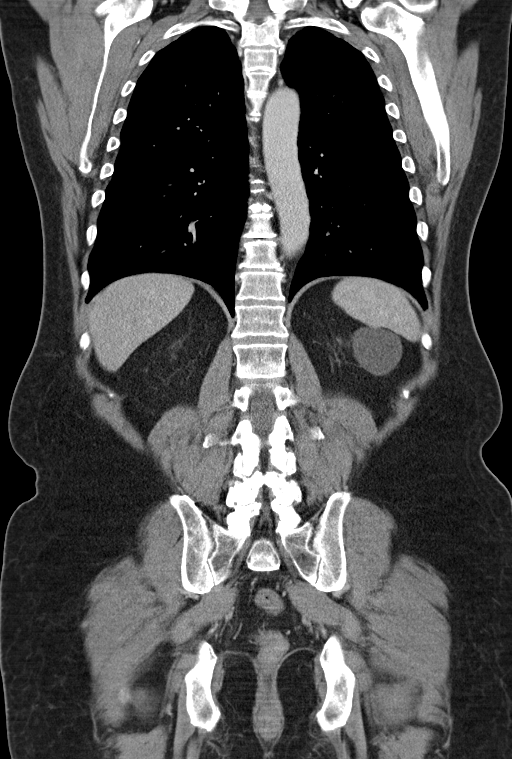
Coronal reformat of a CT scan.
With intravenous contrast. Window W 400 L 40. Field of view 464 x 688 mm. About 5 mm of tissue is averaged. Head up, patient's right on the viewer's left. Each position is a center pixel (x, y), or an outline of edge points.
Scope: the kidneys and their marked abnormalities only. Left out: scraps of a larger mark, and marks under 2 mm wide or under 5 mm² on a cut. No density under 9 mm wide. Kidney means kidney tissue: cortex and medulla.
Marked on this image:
The right kidney is not seen on this cut. No left kidney tissue is outlined on this cut, only the focal lesion.
[{"finding": "focal lesion", "kidney": "left", "size": "48 mm", "density": "mean about 0 HU, close to water in density", "location": "outline (369, 326) (375, 328) (382, 326) (391, 329) (397, 334) (401, 343) (402, 352) (400, 360) (392, 370) (382, 376) (374, 375) (363, 368) (360, 365) (354, 353) (353, 337) (355, 332) (362, 327)"}]